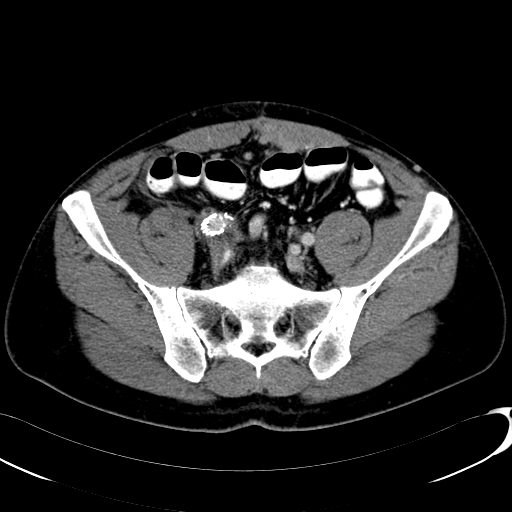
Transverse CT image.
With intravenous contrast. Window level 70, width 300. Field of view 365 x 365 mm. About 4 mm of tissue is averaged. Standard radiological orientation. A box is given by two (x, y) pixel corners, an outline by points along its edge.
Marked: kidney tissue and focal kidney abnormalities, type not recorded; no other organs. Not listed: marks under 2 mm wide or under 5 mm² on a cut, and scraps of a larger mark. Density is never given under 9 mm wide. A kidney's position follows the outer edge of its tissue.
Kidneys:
No kidney is on this slice, which lies about 10 cm below the level of the kidneys.